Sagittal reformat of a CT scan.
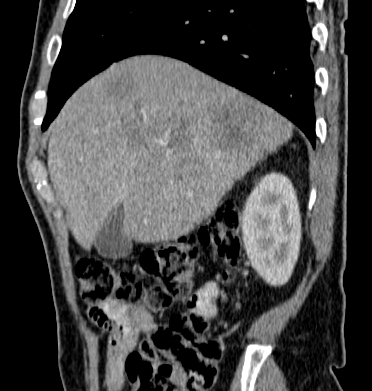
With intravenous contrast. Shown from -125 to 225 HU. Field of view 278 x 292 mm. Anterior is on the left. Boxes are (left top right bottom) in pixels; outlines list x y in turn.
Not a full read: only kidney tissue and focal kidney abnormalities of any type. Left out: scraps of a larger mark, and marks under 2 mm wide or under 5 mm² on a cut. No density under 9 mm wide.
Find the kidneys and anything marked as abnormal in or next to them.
The right renal parenchyma is at (241 172 303 289).
No abnormality is recorded in the right kidney on this cut.